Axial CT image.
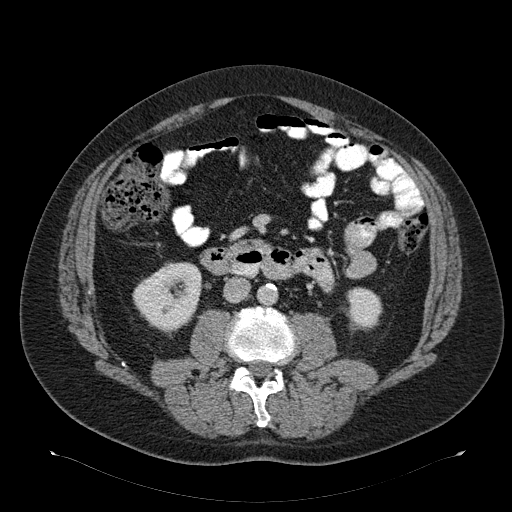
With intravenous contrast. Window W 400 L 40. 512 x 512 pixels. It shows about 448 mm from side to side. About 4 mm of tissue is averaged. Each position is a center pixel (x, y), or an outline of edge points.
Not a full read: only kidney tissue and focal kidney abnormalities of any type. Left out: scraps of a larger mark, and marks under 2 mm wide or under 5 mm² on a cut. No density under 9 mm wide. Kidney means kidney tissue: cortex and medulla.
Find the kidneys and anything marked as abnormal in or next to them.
Right kidney tissue: outline (177, 263) (193, 264) (200, 271) (202, 285) (201, 293) (197, 307) (195, 308) (195, 311) (189, 321) (175, 330) (166, 330) (154, 326) (146, 318) (146, 316) (138, 309) (135, 302) (134, 293) (135, 289) (144, 280) (150, 278) (154, 273) (165, 268) (169, 264); the slice crosses its lower pole. Left kidney tissue: outline (355, 289) (366, 289) (376, 295) (379, 300) (380, 313) (373, 325) (370, 327) (364, 327) (359, 325) (354, 319) (352, 308) (349, 301) (349, 294), cut through its lower pole.
[{"finding": "lesion", "kidney": "right", "site": "posterior part", "size": "7 x 6 mm", "location": "center (164, 310)"},
{"finding": "lesion", "kidney": "right", "notes": "only its edge is cut here", "location": "center (166, 264)"}]
No lesion is recorded in the left kidney on this cut.